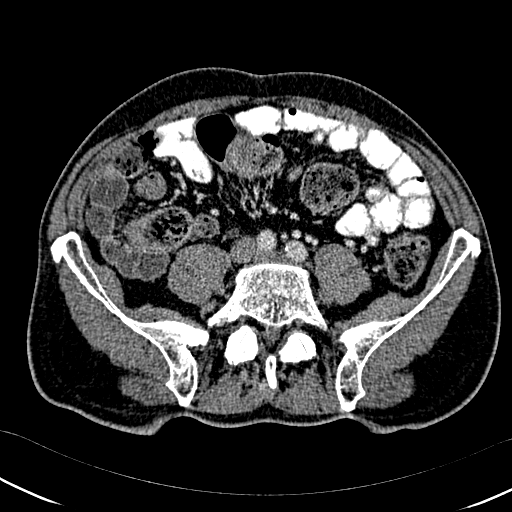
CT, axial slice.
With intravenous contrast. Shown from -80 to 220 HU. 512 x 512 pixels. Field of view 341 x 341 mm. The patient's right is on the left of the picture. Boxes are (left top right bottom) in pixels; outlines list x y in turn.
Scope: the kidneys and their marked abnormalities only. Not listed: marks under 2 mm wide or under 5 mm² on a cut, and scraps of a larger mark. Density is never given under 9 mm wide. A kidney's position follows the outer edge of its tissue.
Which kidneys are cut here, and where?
This slice is roughly 6 cm below the level of the kidneys and shows no kidney.
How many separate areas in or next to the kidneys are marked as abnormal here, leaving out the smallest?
None.